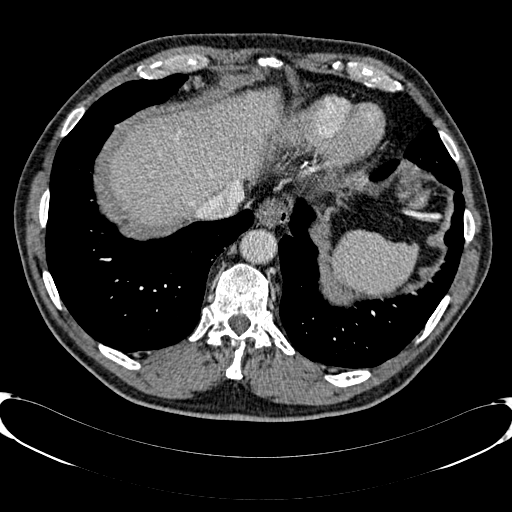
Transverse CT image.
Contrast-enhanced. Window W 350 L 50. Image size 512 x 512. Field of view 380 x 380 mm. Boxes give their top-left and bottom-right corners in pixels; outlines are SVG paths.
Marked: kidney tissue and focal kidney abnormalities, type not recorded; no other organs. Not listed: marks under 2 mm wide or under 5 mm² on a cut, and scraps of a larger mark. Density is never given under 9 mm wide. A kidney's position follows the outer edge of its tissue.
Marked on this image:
This slice is about 5 cm above the level of the kidneys and shows no kidney.